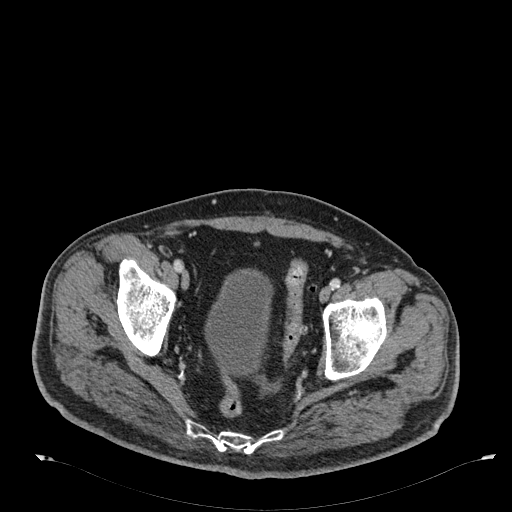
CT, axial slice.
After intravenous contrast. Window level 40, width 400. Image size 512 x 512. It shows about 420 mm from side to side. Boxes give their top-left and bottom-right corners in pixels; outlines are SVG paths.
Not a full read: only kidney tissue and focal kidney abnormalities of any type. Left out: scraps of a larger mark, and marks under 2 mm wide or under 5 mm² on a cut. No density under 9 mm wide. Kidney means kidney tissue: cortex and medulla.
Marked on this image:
This slice is roughly 16 cm below the level of the kidneys and shows no kidney.